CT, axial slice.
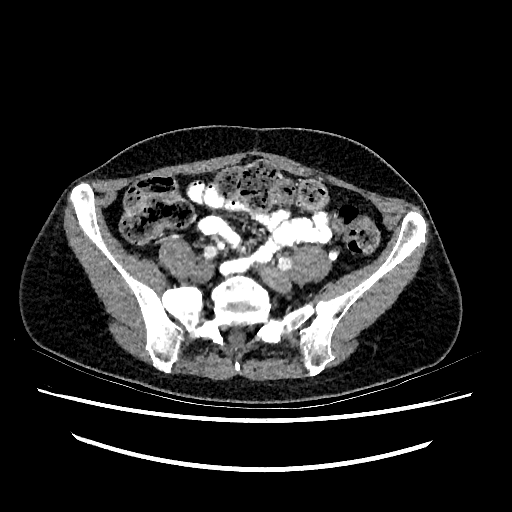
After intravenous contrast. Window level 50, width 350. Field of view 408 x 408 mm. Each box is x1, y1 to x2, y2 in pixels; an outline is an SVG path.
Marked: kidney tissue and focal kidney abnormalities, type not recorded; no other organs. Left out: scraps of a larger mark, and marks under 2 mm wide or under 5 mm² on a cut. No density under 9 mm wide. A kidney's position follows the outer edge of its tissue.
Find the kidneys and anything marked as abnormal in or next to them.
The slice lies below the level of the kidneys, by roughly 7 cm; no kidney tissue is cut.